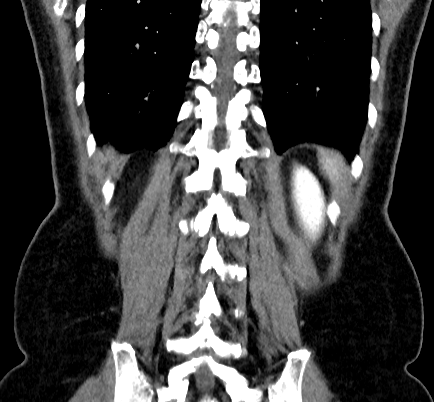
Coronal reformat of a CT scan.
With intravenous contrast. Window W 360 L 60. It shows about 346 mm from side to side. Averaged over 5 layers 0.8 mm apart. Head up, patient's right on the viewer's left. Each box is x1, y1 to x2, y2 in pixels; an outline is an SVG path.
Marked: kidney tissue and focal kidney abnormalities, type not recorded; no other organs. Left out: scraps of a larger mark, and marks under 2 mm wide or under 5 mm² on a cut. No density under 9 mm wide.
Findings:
No right kidney on this image. Left kidney tissue: x1=290 y1=164 x2=327 y2=240.
No focal abnormality is marked in the left kidney on this image.